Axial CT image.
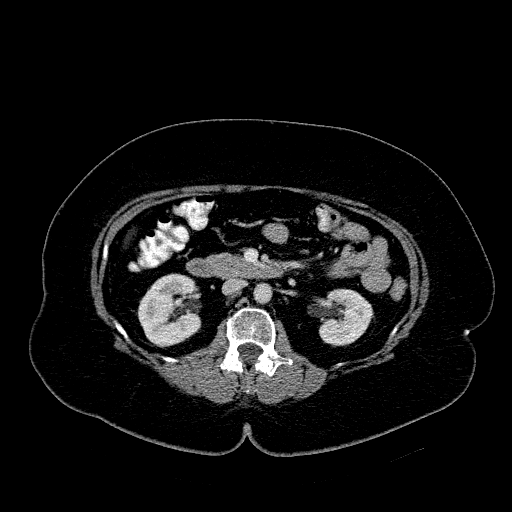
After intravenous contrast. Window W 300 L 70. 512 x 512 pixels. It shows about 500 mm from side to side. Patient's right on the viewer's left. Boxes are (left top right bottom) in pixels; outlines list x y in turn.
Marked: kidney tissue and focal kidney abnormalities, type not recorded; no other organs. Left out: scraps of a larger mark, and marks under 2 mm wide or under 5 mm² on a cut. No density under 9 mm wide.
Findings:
Right kidney tissue: outline (170 274 184 275 191 279 195 283 195 287 190 293 188 292 185 295 176 294 172 297 172 300 170 302 171 313 168 322 175 323 182 317 186 316 187 312 190 316 195 315 199 318 200 326 194 333 180 340 182 342 170 345 156 345 152 343 152 341 148 338 146 333 143 331 143 327 138 315 138 309 142 298 144 297 145 299 153 286 163 279 160 277 164 277); the slice crosses its interpolar region. Left kidney tissue: outline (336 289 351 289 355 291 360 294 359 295 366 301 369 301 372 307 372 318 367 330 354 342 345 345 330 344 326 342 321 337 320 334 320 327 327 320 336 320 338 322 345 317 345 303 345 306 336 301 332 301 331 307 328 305 328 295 332 293 333 290); the slice crosses its interpolar region.
No abnormality is recorded in either kidney on this cut.